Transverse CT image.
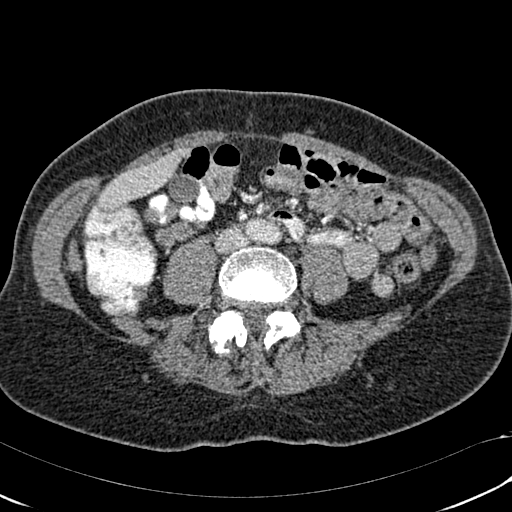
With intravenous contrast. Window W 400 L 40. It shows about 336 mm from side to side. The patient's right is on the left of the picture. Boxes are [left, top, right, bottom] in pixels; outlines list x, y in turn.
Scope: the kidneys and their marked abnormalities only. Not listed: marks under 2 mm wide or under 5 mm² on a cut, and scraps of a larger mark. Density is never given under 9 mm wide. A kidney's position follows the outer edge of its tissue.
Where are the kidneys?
This slice is less than 3 cm below the level of the kidneys and shows no kidney.
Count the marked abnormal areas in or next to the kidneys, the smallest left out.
None.